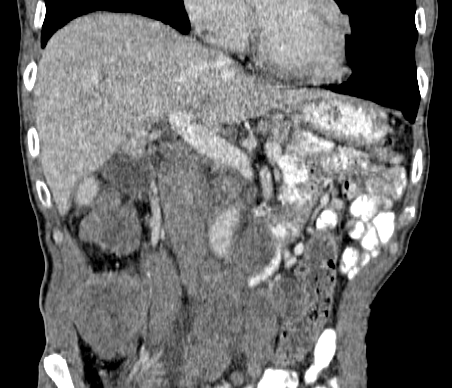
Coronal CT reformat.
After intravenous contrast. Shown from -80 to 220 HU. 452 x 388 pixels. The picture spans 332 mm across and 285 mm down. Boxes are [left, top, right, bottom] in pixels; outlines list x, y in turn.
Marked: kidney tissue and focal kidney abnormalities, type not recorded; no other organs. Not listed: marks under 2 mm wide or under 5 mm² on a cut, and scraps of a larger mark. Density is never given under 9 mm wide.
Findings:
Right kidney tissue: outline [85, 178, 92, 178, 97, 184, 99, 191, 97, 194, 97, 198, 94, 202, 92, 204, 85, 204, 82, 206, 83, 207, 81, 208, 78, 204, 78, 201, 76, 196, 77, 195, 77, 190]. No left kidney on this image.
No abnormality is recorded in the right kidney on this cut.